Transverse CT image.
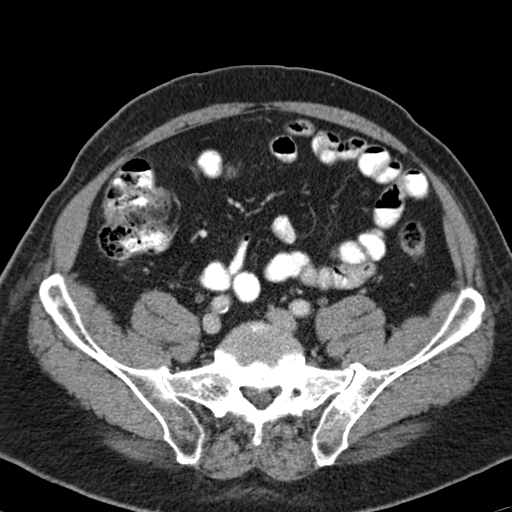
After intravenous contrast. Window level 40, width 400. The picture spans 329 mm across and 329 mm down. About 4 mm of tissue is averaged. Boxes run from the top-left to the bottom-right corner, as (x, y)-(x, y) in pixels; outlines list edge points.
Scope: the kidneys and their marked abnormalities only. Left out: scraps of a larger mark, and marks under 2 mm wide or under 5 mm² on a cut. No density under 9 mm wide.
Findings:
No kidney is on this slice, which lies roughly 6 cm below the level of the kidneys.